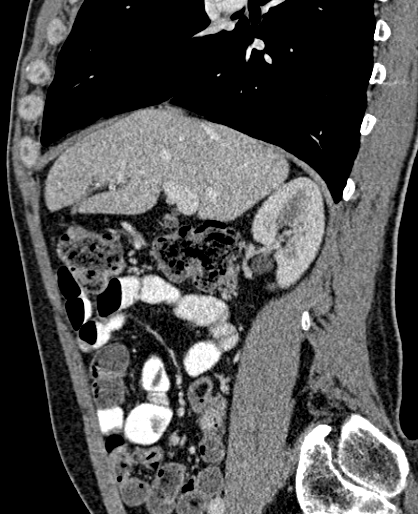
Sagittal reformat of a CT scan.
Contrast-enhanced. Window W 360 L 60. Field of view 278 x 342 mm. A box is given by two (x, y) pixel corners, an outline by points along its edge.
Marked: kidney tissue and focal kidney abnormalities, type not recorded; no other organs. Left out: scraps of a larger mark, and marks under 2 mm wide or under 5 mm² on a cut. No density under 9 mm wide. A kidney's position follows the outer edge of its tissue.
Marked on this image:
Right kidney tissue: outline (295, 179) (307, 179) (313, 184) (315, 184) (322, 191) (325, 227) (323, 230) (322, 242) (320, 244) (316, 256) (310, 265) (296, 281) (288, 287) (282, 287) (277, 281) (277, 252) (275, 250) (266, 249) (264, 245) (254, 236) (253, 222) (259, 208) (263, 203) (273, 193) (275, 193) (277, 190).
The right kidney shows no marked lesion here.